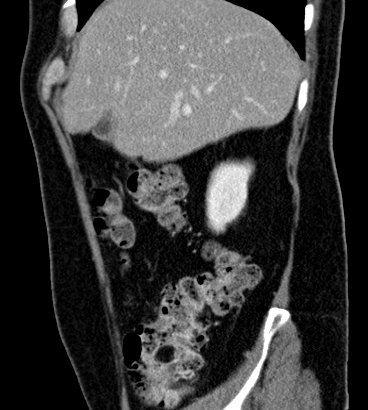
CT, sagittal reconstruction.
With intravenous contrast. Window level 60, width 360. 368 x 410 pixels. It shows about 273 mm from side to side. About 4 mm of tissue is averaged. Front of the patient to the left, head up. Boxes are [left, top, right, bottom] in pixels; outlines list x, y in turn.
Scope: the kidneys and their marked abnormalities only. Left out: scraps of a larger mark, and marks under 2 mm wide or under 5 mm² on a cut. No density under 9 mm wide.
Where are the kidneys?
The right renal parenchyma is at [206, 161, 254, 231].
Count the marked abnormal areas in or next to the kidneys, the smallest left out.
None.
No abnormality is recorded in the right kidney on this cut.